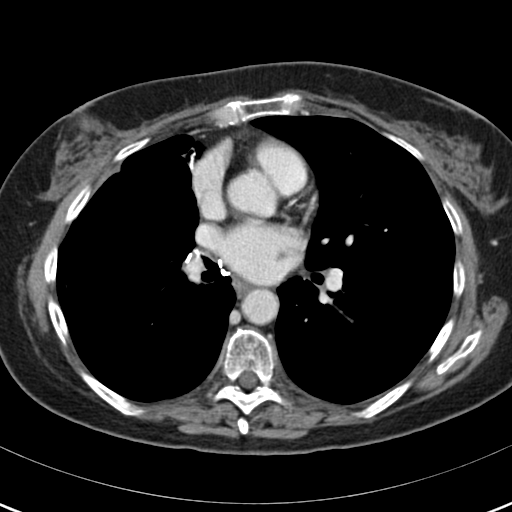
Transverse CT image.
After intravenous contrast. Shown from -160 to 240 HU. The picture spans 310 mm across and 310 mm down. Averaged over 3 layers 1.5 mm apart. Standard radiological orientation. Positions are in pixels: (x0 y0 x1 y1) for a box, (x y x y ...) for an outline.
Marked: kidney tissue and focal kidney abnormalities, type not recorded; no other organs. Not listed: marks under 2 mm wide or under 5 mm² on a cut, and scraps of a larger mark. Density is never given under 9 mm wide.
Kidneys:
The slice lies above the level of the kidneys, by about 11 cm; no kidney tissue is cut.